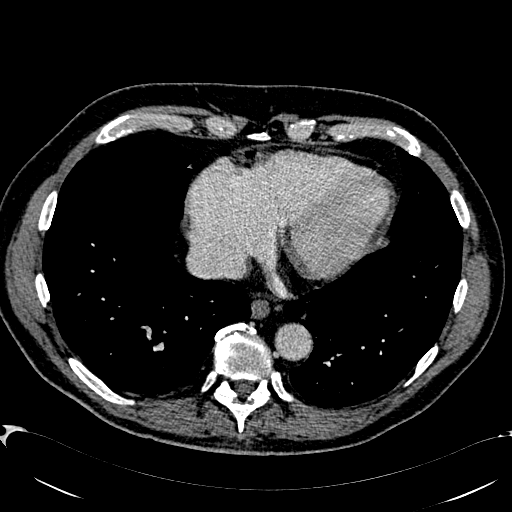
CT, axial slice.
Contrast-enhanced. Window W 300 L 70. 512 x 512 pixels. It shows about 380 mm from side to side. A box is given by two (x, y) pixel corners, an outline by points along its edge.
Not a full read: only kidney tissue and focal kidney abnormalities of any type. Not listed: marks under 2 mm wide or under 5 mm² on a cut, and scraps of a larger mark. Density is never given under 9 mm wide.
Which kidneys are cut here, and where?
This slice is roughly 8 cm above the level of the kidney and shows no kidney.
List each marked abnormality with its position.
None.